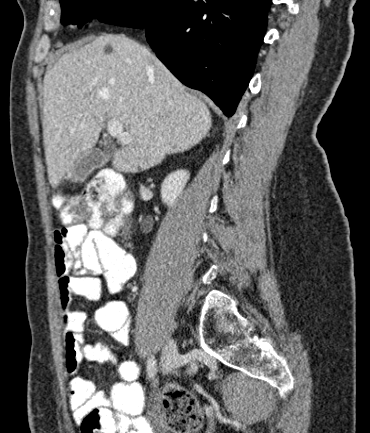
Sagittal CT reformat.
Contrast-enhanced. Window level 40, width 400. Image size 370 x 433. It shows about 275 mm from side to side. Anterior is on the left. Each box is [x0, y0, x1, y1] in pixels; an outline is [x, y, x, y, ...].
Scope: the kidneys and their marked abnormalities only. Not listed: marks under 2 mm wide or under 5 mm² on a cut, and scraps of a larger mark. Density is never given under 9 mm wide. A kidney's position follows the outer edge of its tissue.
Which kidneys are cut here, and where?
The right renal parenchyma is at [160, 168, 190, 205].
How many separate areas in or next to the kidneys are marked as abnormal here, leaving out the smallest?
None.
No abnormality is recorded in the right kidney on this cut.